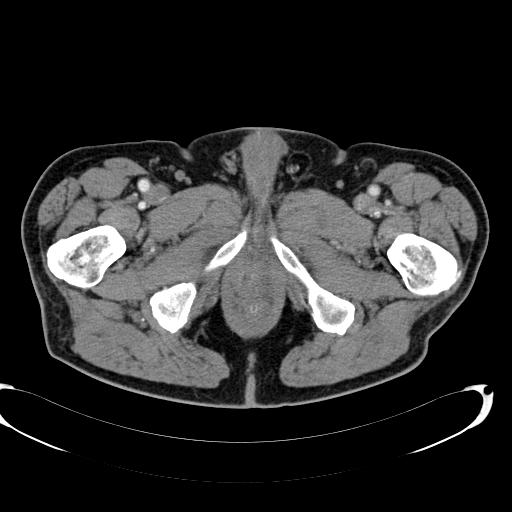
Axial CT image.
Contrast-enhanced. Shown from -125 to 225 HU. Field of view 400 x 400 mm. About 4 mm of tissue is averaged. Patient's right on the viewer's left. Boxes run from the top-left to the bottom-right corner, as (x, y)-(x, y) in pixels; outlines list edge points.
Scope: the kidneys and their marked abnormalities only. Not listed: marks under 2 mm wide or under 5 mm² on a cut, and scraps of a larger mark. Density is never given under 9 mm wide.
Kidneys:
This slice is about 21 cm below the level of the kidney and shows no kidney.